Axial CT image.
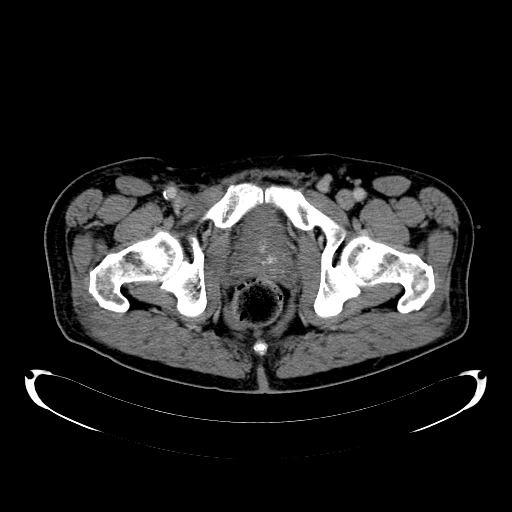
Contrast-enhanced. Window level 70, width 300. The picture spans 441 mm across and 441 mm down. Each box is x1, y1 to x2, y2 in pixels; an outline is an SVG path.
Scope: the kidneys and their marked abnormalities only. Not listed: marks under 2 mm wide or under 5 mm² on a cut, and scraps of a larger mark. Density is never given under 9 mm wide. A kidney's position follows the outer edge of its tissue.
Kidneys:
This slice is about 17 cm below the level of the kidneys and shows no kidney.